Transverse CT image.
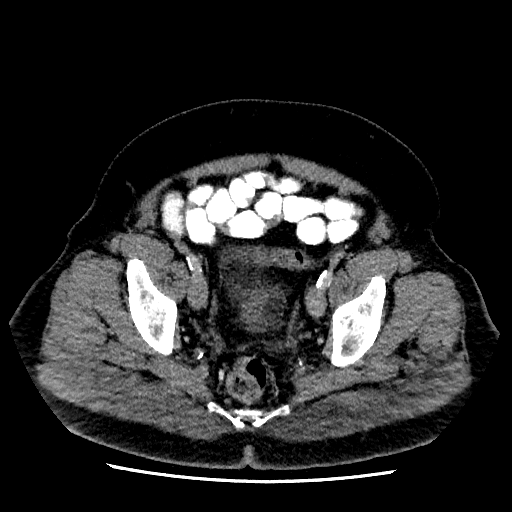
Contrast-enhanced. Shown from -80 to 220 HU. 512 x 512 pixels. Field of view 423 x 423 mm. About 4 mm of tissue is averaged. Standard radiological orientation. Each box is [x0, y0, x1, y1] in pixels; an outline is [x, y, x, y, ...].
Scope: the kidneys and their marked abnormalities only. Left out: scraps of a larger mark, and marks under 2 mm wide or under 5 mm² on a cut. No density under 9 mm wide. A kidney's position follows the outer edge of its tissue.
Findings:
The slice lies below the level of the kidneys, by about 10 cm; no kidney tissue is cut.